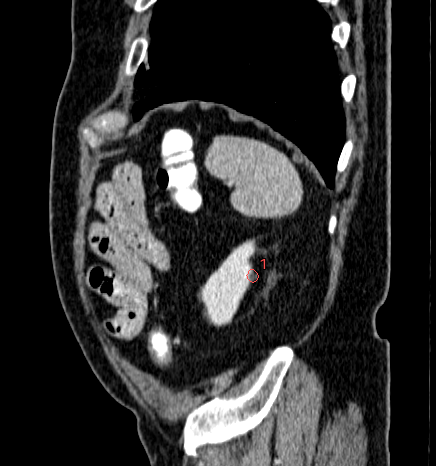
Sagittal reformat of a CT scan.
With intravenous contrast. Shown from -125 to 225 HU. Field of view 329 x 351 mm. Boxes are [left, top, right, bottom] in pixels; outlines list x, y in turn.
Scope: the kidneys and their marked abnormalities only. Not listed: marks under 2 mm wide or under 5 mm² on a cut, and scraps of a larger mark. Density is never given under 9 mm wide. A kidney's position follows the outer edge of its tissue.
Left kidney [199, 239, 256, 328].
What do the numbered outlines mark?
1. Focal abnormality of the left kidney, posterior middle third, 8 mm.